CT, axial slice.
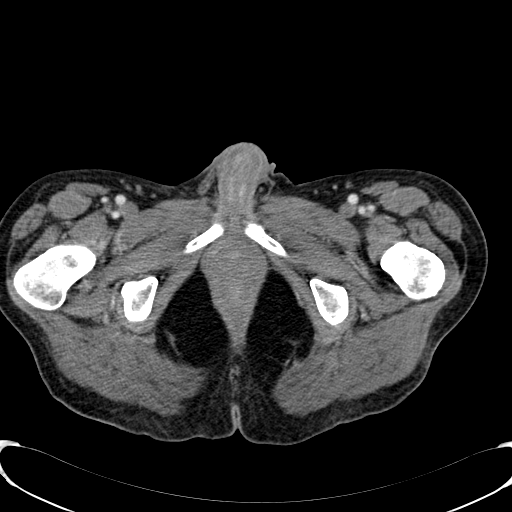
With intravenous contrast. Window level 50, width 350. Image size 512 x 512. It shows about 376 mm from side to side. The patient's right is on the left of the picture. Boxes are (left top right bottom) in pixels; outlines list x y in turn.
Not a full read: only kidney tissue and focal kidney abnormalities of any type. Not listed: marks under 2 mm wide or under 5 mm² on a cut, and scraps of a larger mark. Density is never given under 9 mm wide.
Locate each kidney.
The slice lies below the level of the kidneys, by about 20 cm; no kidney tissue is cut.
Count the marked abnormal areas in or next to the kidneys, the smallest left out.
None.